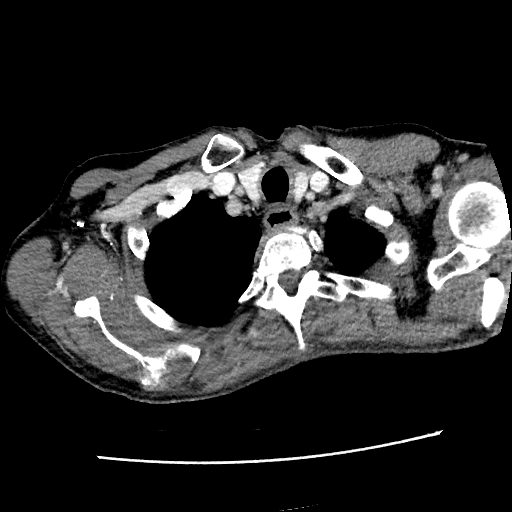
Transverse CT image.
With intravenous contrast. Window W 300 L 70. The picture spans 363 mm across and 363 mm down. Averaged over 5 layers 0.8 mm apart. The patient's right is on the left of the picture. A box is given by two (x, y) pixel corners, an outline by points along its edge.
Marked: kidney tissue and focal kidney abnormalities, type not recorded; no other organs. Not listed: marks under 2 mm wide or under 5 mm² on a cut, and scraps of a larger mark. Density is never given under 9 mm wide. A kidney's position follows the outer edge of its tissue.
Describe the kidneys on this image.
This slice is roughly 20 cm above the level of the kidneys and shows no kidney.